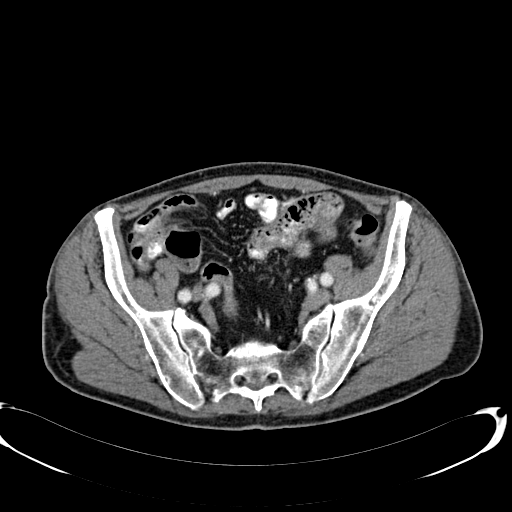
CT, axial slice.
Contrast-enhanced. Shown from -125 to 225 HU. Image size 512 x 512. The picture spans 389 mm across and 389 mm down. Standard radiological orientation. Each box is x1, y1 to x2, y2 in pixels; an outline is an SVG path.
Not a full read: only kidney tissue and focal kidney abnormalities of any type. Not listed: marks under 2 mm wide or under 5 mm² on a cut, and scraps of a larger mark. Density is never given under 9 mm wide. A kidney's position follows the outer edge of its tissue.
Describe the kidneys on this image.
The slice lies below the level of the kidney, by about 10 cm; no kidney tissue is cut.